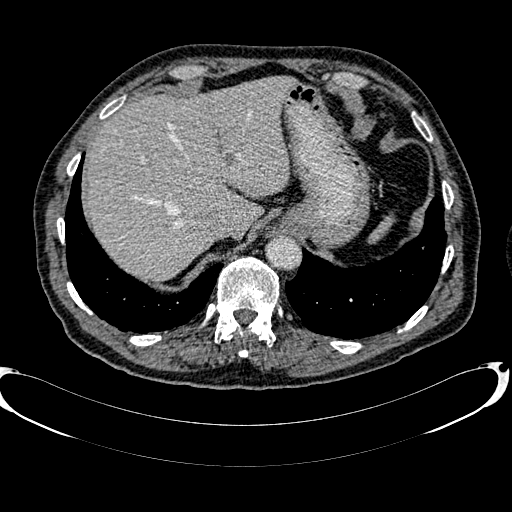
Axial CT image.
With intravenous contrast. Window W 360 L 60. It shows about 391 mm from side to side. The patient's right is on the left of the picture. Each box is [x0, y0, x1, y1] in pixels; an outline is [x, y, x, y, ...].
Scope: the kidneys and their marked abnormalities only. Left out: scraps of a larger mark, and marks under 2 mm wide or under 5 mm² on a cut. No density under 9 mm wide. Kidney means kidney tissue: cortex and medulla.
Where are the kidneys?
No kidney is on this slice, which lies about 3 cm above the level of the kidneys.
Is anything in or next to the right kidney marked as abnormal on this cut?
No.
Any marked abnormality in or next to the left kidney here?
No.